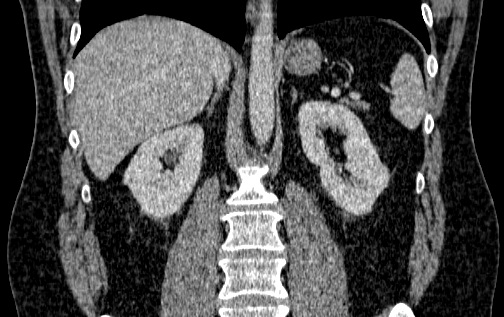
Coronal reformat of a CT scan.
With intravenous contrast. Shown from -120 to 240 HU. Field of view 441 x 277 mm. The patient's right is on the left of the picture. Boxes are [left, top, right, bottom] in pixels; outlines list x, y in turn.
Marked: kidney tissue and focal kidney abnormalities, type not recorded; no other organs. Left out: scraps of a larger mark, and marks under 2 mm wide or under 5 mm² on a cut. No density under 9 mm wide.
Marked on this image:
The right renal parenchyma is at [122, 120, 207, 221]. Left kidney [297, 99, 391, 216].
No abnormality is recorded in either kidney on this cut.